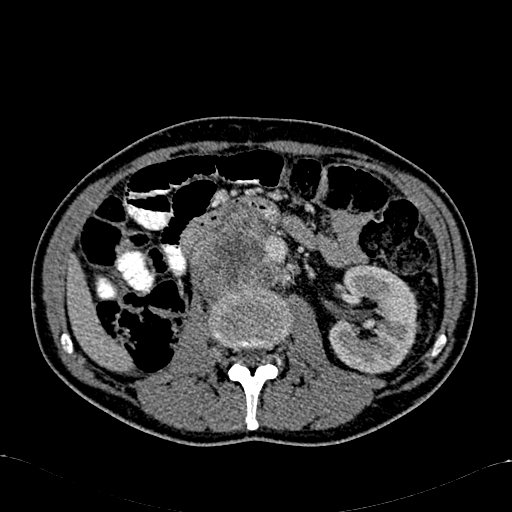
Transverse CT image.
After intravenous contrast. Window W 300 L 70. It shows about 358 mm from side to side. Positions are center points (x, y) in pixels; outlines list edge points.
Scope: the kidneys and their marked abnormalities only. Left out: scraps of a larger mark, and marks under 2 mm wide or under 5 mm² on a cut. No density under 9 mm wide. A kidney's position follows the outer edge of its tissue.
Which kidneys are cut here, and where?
The right renal fossa holds no kidney. Left kidney tissue: outline (356, 266) (378, 266) (380, 268) (389, 270) (394, 275) (402, 279) (409, 286) (409, 288) (412, 290) (413, 294) (416, 297) (416, 302) (418, 303) (418, 313) (416, 314) (416, 322) (418, 323) (418, 328) (416, 329) (415, 340) (413, 341) (412, 348) (410, 349) (408, 355) (398, 368) (391, 370) (390, 372) (366, 373) (360, 372) (357, 369) (350, 368) (342, 360) (339, 359) (339, 357) (336, 355) (335, 351) (332, 348) (332, 344) (330, 343) (330, 329) (333, 325) (335, 325) (338, 322) (349, 323) (354, 328) (358, 329) (358, 335) (361, 339) (372, 339) (375, 337) (375, 329) (378, 327) (378, 322) (382, 318) (382, 317) (379, 315) (379, 306) (374, 300) (370, 299) (369, 297) (350, 296) (350, 294) (346, 290) (346, 272) (352, 267), at the level of its middle third.
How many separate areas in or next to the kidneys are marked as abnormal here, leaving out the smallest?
None.
No abnormality is recorded in the left kidney on this cut.